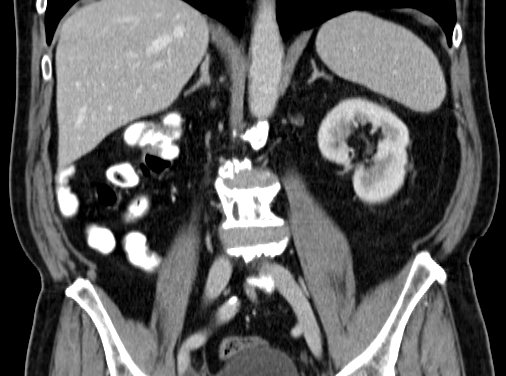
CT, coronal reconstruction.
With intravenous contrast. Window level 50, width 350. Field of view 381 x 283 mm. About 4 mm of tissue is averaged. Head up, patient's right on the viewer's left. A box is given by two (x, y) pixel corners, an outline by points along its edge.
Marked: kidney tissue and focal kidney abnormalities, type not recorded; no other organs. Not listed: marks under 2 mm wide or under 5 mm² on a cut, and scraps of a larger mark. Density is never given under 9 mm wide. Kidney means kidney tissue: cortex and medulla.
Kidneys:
The right kidney is absent. The left renal parenchyma is at (316, 96)-(411, 205).
Focal lesion of the left kidney, lateral middle third, 9 x 7 mm, at (402, 160)-(415, 172).